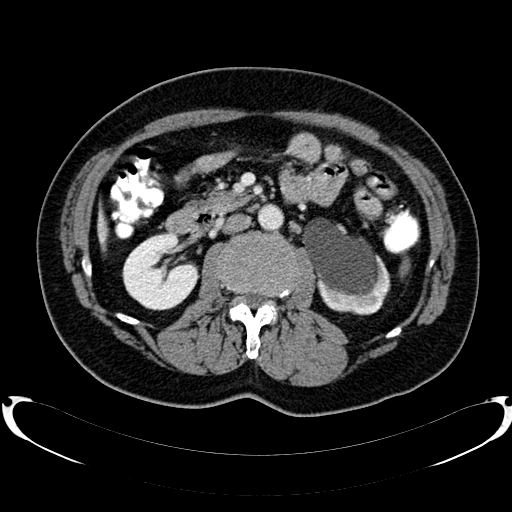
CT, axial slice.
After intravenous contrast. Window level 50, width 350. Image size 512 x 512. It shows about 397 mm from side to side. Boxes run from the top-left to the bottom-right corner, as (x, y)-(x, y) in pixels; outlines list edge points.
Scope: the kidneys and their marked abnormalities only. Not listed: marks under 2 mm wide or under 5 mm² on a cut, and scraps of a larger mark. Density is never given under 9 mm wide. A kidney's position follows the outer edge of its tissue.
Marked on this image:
Right kidney tissue: outline (161, 234) (177, 236) (177, 245) (168, 253) (163, 255) (159, 261) (153, 265) (152, 267) (161, 272) (161, 281) (159, 283) (165, 284) (168, 281) (171, 272) (175, 268) (185, 266) (186, 264) (191, 264) (196, 268) (197, 280) (190, 293) (187, 295) (187, 297) (177, 306) (166, 310) (153, 310) (140, 304) (142, 303) (138, 302) (137, 299) (132, 294) (130, 295) (129, 292) (127, 292) (124, 284) (123, 270) (126, 260) (128, 260) (130, 254) (139, 245) (142, 244) (144, 241) (150, 239) (152, 236) (157, 236); the slice crosses its mid portion. Left kidney tissue: outline (376, 256) (383, 262) (388, 272) (390, 280) (388, 293) (383, 300) (382, 306) (379, 310) (371, 314) (333, 311) (321, 298) (317, 283) (319, 279) (324, 280) (331, 288) (349, 294) (362, 295) (367, 293) (375, 283) (377, 277); the slice crosses its mid portion.
No focal abnormality is marked in either kidney on this image.